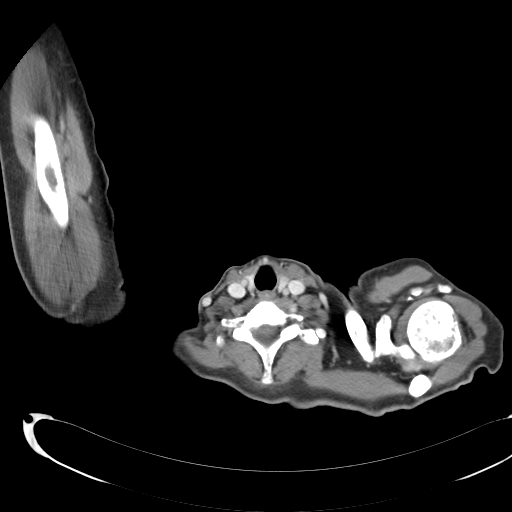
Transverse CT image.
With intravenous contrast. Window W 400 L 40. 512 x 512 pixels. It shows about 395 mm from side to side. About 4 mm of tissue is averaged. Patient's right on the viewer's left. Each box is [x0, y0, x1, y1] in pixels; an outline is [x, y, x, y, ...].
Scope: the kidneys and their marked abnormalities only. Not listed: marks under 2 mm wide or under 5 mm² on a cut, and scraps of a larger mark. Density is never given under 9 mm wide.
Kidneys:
The slice lies above the level of the kidneys, by roughly 24 cm; no kidney tissue is cut.